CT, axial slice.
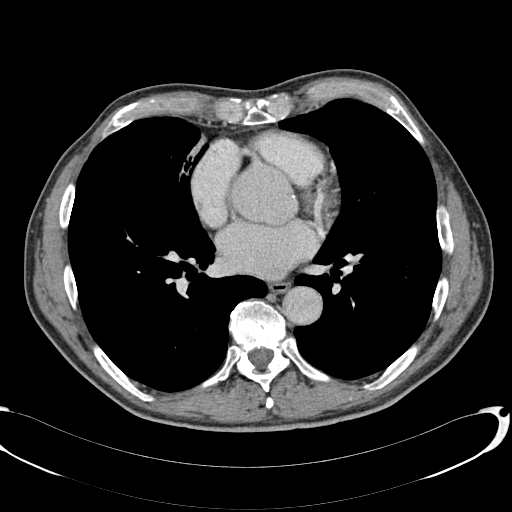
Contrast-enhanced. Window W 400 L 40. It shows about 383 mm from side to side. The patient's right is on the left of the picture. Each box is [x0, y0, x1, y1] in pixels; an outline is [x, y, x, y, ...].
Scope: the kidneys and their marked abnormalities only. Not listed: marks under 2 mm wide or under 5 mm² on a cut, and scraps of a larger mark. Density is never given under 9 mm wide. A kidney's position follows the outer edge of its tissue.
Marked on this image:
This slice is roughly 12 cm above the level of the kidneys and shows no kidney.